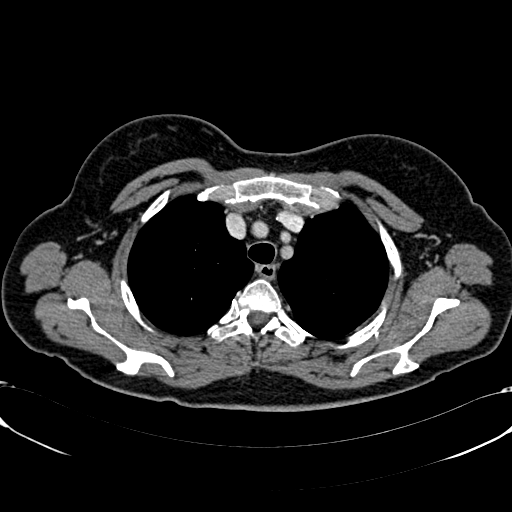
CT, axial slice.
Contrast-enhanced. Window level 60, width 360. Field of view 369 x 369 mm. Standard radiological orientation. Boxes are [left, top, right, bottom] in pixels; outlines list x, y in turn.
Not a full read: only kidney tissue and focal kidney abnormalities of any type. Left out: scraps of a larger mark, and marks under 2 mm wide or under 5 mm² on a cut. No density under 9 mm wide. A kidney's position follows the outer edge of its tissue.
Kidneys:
The slice lies above the level of the kidneys, by about 21 cm; no kidney tissue is cut.